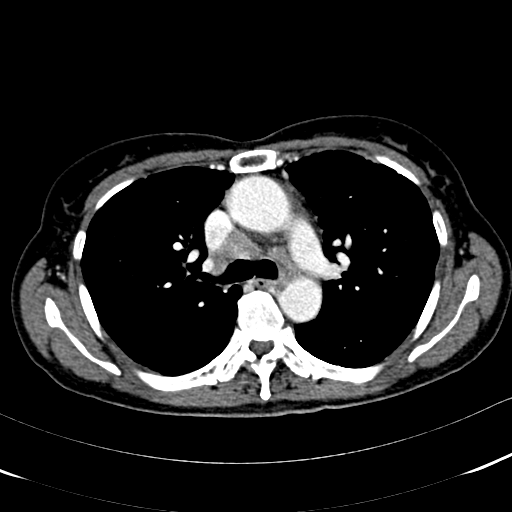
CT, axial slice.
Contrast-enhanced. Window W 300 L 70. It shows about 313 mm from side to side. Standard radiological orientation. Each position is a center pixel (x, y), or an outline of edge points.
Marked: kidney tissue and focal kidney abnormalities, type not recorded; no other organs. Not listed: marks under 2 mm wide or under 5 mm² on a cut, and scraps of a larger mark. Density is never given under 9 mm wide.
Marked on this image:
No kidney is on this slice, which lies roughly 14 cm above the level of the kidneys.